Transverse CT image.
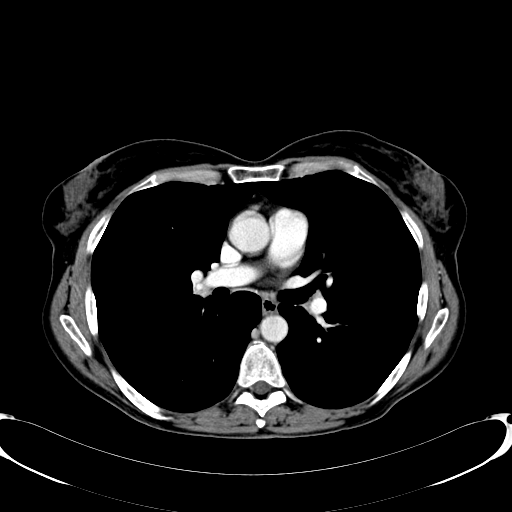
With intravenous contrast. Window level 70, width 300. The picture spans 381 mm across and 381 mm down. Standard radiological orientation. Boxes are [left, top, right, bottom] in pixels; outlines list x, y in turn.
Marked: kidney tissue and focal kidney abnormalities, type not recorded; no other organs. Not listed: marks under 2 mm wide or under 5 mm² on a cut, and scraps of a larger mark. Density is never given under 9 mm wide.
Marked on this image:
No kidney is on this slice, which lies about 14 cm above the level of the kidneys.